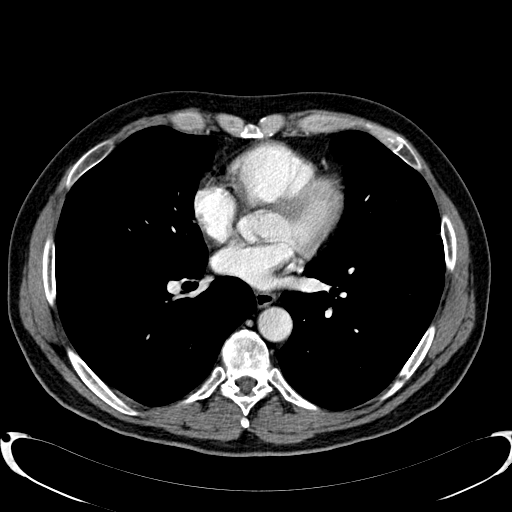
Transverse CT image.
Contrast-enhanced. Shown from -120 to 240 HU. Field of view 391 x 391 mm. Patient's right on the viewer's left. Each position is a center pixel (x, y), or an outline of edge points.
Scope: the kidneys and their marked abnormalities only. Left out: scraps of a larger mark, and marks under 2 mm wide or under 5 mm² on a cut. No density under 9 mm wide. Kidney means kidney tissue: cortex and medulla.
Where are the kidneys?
The slice lies above the level of the kidney, by roughly 14 cm; no kidney tissue is cut.
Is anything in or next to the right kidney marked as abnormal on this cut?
No.
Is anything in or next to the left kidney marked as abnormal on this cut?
No.